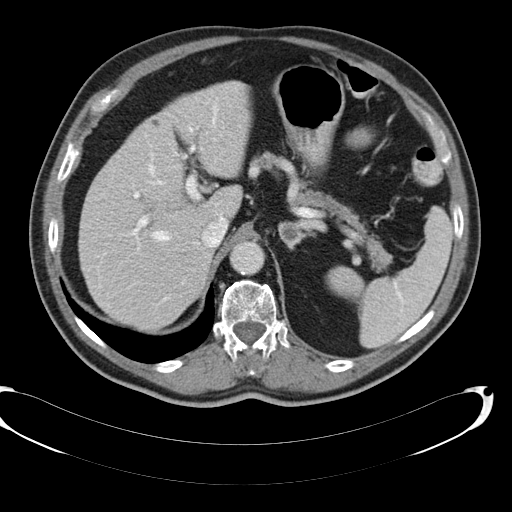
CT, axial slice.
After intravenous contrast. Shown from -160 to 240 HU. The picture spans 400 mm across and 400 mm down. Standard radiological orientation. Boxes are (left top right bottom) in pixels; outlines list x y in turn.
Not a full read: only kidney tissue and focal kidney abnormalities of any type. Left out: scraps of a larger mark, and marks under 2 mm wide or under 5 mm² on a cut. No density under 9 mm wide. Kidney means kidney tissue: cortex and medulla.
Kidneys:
This slice is less than 3 cm above the level of the kidney and shows no kidney.